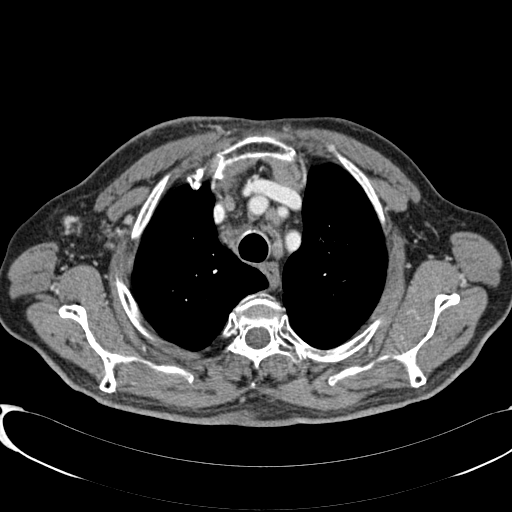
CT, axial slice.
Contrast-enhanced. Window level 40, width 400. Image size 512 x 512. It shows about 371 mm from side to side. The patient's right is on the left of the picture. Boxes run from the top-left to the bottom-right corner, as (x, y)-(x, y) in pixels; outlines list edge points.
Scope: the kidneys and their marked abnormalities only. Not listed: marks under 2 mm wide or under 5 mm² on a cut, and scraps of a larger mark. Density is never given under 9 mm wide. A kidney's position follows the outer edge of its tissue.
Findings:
The slice lies above the level of the kidneys, by about 21 cm; no kidney tissue is cut.